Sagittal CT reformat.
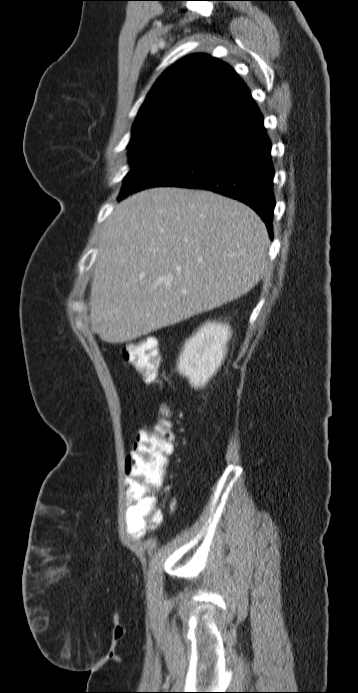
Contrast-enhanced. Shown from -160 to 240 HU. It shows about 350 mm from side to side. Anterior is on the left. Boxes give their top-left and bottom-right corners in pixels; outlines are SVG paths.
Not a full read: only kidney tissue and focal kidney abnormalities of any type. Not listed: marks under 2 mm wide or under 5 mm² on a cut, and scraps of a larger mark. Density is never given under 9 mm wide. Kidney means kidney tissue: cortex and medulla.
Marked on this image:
Right kidney tissue: x1=178 y1=321 x2=231 y2=387.
The right kidney shows no marked focal abnormality here.